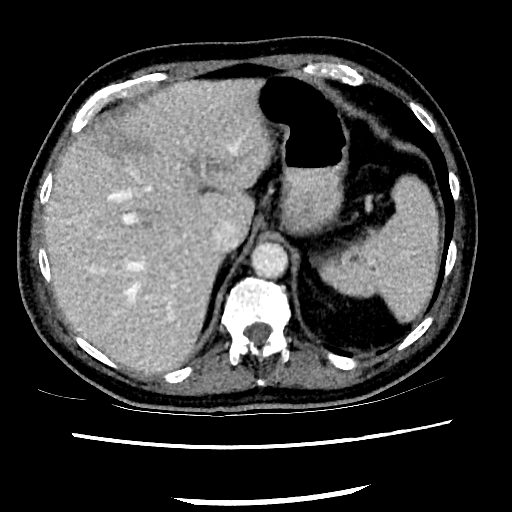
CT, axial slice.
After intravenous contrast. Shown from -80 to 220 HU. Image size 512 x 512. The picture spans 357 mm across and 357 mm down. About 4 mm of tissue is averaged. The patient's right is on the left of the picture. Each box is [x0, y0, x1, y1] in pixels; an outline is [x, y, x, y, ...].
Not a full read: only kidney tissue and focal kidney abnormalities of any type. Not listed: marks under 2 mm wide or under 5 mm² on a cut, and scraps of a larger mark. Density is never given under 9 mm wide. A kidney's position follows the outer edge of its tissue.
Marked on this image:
The slice lies above the level of the kidneys, by less than 3 cm; no kidney tissue is cut.